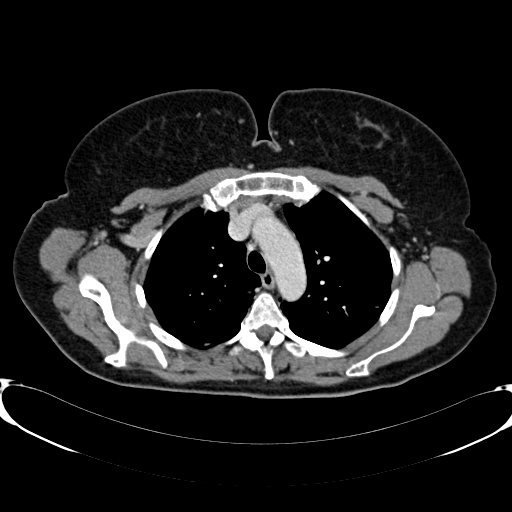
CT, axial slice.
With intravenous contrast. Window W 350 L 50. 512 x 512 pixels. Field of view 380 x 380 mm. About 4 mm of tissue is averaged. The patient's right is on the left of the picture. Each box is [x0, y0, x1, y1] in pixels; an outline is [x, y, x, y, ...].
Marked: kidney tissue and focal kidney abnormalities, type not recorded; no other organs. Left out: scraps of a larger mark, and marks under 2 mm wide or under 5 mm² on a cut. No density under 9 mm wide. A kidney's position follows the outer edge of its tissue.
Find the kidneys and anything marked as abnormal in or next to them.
No kidney is on this slice, which lies roughly 15 cm above the level of the kidneys.